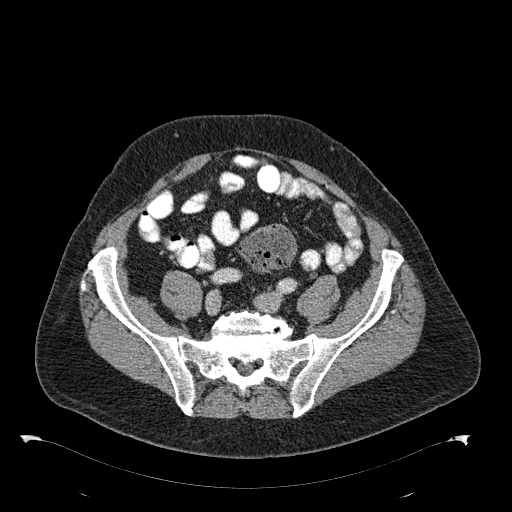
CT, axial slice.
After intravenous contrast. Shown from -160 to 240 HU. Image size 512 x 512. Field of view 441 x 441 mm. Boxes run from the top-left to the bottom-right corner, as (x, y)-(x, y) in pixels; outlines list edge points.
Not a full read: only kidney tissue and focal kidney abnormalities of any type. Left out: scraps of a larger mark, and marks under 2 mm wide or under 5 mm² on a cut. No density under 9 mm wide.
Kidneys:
This slice is roughly 9 cm below the level of the kidneys and shows no kidney.